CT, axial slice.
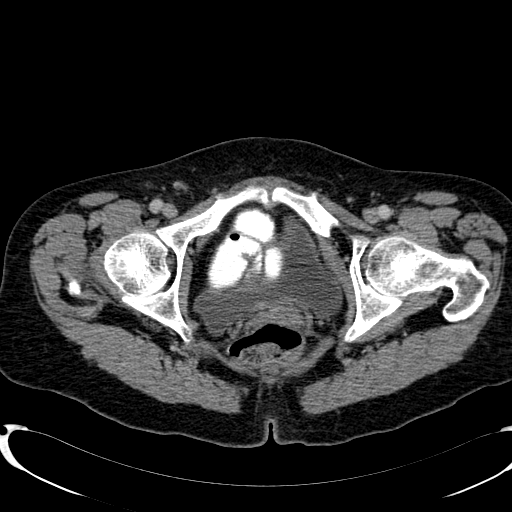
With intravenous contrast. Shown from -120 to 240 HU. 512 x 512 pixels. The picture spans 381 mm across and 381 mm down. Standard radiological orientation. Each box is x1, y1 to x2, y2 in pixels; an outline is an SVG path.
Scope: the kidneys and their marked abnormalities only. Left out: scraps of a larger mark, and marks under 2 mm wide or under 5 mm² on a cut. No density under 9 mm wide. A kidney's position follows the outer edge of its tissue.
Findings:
This slice is about 16 cm below the level of the kidneys and shows no kidney.